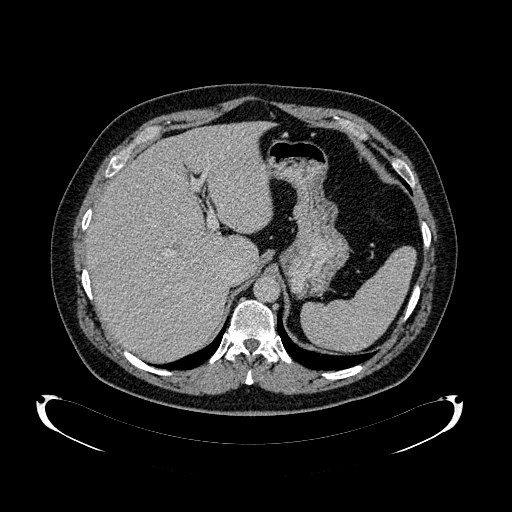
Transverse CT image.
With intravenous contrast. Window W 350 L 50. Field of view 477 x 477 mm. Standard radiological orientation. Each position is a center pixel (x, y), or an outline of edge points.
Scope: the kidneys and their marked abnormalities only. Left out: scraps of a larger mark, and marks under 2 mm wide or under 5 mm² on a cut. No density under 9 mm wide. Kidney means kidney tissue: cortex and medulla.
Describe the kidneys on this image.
The slice lies above the level of the kidneys, by roughly 3 cm; no kidney tissue is cut.